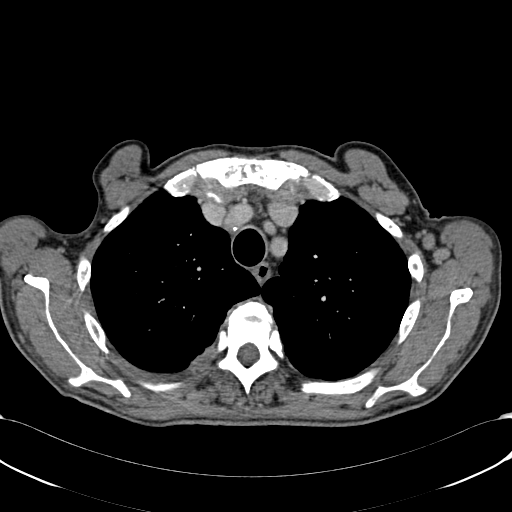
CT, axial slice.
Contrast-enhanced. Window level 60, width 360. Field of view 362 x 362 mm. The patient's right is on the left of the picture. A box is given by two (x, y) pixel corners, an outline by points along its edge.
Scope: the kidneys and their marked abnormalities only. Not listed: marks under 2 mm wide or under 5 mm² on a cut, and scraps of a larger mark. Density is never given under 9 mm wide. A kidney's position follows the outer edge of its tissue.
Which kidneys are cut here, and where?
No kidney is on this slice, which lies roughly 24 cm above the level of the kidneys.
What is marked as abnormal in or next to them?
None.